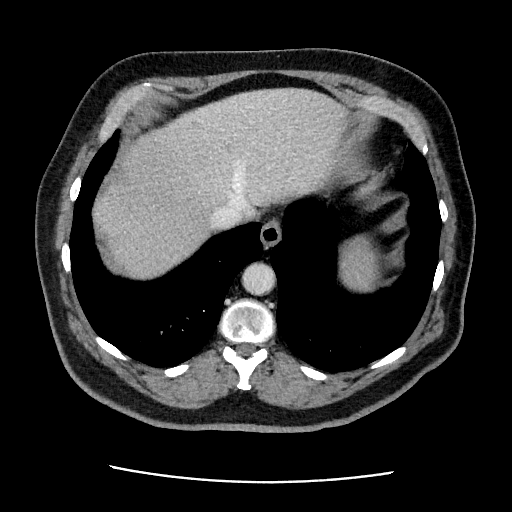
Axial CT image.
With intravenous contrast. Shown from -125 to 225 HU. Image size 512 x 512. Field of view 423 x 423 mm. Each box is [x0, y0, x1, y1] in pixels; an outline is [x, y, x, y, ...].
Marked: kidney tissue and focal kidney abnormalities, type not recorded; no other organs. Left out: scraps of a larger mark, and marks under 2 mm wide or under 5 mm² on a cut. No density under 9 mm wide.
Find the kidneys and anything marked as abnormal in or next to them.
This slice is roughly 4 cm above the level of the kidneys and shows no kidney.